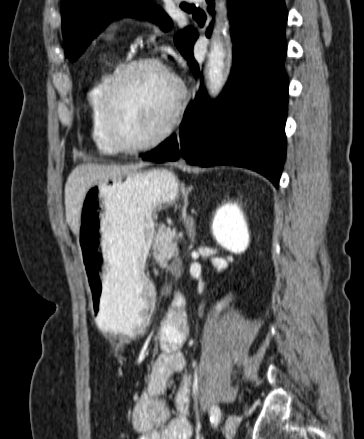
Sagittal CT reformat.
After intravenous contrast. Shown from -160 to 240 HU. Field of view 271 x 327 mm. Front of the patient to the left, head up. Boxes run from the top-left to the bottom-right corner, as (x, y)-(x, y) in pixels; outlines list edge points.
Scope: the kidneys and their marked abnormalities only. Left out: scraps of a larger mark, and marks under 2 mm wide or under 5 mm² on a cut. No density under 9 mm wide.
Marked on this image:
Left kidney (209, 200)-(252, 256).
No focal abnormality is marked in the left kidney on this image.